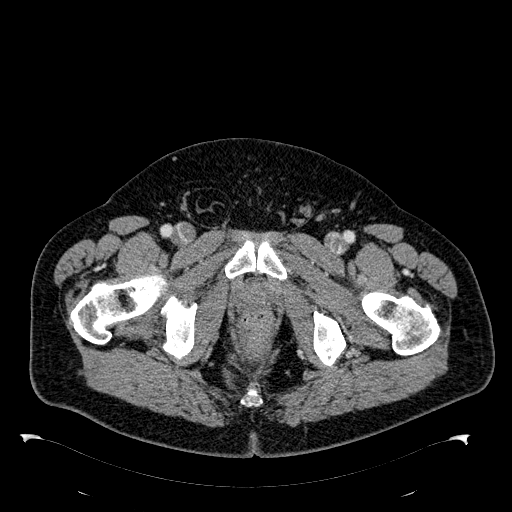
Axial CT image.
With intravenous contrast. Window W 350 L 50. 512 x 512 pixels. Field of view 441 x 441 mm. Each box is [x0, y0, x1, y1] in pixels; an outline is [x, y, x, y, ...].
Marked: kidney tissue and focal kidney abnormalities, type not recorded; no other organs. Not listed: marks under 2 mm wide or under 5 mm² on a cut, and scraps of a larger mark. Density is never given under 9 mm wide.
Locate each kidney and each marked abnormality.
No kidney is on this slice, which lies roughly 21 cm below the level of the kidneys.